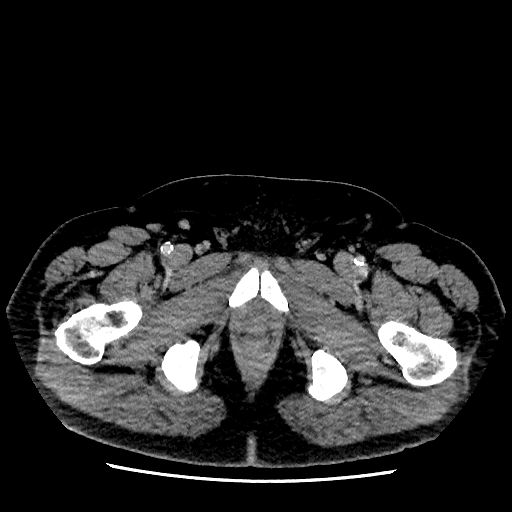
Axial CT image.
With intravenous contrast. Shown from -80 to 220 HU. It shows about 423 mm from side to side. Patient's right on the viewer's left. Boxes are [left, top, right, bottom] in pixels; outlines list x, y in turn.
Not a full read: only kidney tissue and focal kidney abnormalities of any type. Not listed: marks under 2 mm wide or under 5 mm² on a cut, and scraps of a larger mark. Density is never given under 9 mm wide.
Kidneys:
This slice is roughly 18 cm below the level of the kidneys and shows no kidney.